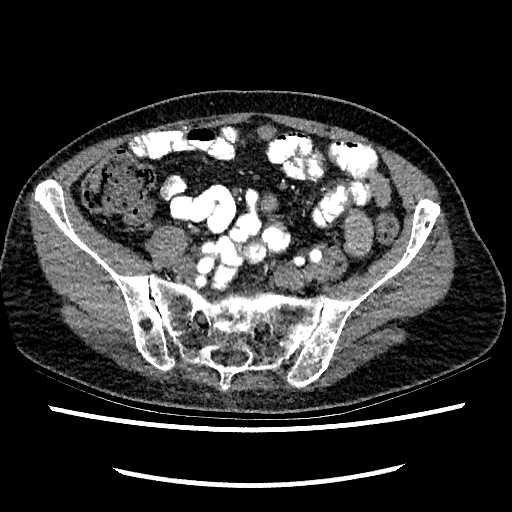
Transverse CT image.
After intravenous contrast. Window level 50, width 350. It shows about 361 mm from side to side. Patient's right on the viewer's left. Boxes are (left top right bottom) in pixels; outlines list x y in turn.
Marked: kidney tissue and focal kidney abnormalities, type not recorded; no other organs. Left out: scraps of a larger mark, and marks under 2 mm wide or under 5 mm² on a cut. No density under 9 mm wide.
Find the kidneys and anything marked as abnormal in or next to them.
The slice lies below the level of the kidneys, by roughly 4 cm; no kidney tissue is cut.